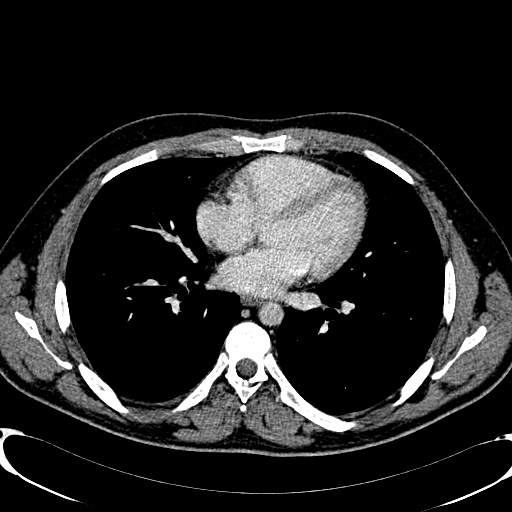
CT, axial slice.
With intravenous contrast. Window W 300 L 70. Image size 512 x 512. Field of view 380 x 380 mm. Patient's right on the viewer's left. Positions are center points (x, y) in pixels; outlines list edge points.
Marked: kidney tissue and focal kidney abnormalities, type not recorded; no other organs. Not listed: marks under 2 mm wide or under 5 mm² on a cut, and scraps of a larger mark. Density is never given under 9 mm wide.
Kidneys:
This slice is about 11 cm above the level of the kidneys and shows no kidney.